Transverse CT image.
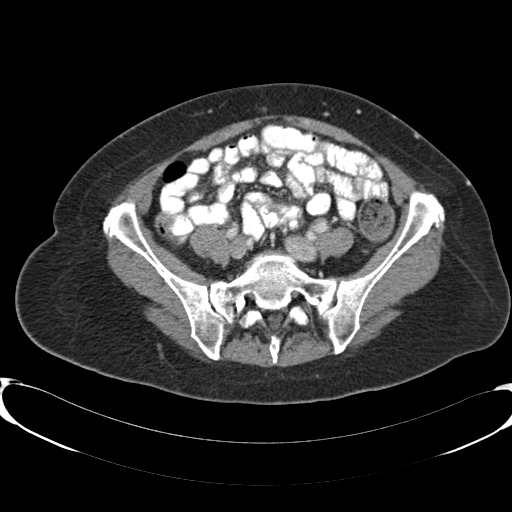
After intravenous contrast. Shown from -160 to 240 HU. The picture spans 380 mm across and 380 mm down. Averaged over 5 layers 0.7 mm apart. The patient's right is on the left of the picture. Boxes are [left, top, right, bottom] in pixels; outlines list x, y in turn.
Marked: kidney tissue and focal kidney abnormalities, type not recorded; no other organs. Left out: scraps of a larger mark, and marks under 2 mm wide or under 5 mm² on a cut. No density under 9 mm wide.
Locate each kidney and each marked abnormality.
This slice is roughly 7 cm below the level of the kidneys and shows no kidney.